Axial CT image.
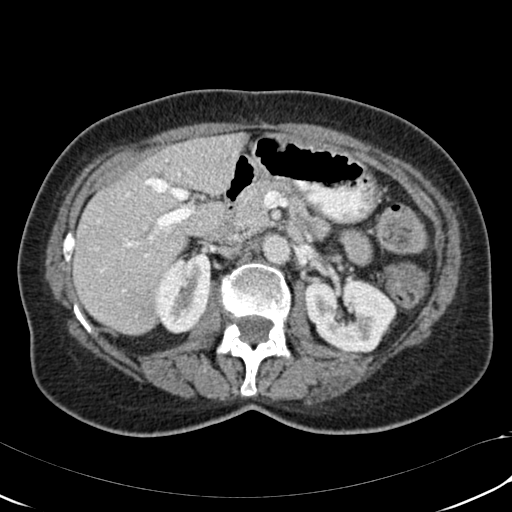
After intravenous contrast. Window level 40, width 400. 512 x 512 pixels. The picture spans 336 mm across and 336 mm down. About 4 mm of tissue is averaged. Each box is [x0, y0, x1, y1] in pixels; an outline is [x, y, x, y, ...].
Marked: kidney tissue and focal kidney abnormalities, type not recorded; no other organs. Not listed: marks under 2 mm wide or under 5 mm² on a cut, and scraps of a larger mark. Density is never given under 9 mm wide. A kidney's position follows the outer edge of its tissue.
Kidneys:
Right kidney tissue: [153, 252, 213, 335]; the slice crosses its upper pole. The left renal parenchyma is at [304, 280, 398, 354].
No focal abnormality is marked in either kidney on this image.